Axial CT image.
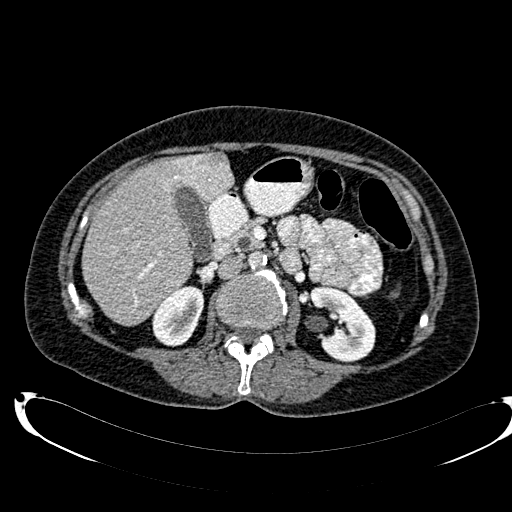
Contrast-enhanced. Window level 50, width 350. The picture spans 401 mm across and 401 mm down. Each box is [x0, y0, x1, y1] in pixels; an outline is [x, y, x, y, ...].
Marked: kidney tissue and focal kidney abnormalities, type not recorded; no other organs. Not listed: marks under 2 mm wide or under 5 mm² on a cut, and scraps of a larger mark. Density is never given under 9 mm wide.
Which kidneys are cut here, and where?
Right kidney tissue: [151, 285, 206, 348]; the slice crosses its upper pole. The left renal parenchyma is at [310, 285, 377, 363], cut through its interpolar region.
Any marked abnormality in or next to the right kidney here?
No. No focal abnormality is marked in the right kidney on this image.
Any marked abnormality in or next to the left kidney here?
No. The left kidney shows no marked focal lesion here.